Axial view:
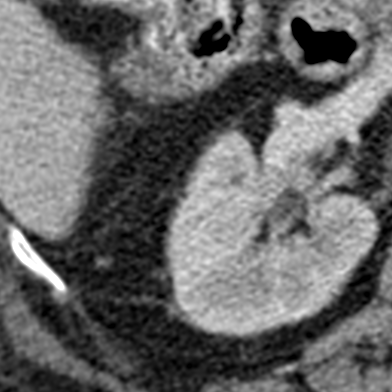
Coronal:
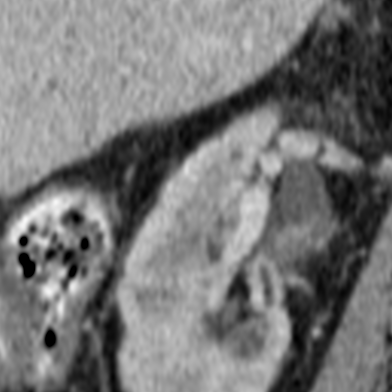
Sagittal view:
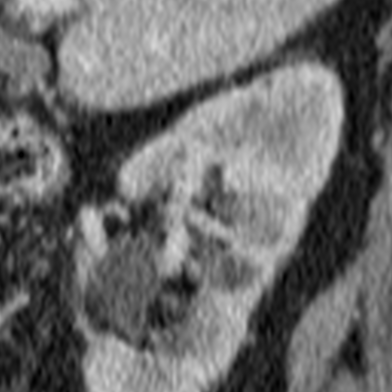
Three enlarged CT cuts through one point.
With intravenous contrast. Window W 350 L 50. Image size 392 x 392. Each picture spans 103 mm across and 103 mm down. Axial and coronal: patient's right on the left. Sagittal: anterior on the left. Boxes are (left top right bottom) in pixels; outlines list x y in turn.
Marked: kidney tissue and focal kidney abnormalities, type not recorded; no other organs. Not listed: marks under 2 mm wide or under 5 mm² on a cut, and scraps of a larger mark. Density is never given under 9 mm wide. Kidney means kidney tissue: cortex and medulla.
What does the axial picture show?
Right kidney (163 127 381 336).
- Abnormality of the right kidney, anterior part, 5 mm, at (229 168 251 190).
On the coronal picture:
Right kidney (114 102 293 391) (cut off by the picture's edge).
Abnormality of the right kidney, at (228 145 248 161); smaller than 5 mm in this plane.
8 mm abnormality of the right kidney, medial part, at (236 327 268 360).
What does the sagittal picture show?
Right kidney tissue: (81 56 348 391) (cut off by the picture's edge).
- The right kidney has an abnormality of 5 mm, at (160 337 183 359).
- Abnormality of the right kidney, at (169 145 188 161); under 5 mm on this cut.
- Abnormality of the right kidney, at (200 378 223 391); cut off by the picture's edge.
- The right kidney has an abnormality of 11 mm, interpolar region, at (218 253 263 291).
- Right renal abnormality, at (257 77 275 92); smaller than 5 mm in this plane.
- 5 mm abnormality of the right kidney, interpolar region, at (261 223 284 243).
Axial (229 168 251 190), coronal (228 145 248 161) and sagittal (169 145 188 161) show the same abnormality: right kidney, anterior part, at the junction of the interpolar region and upper pole, transverse 5 mm, AP 5 mm, craniocaudal 3 mm.